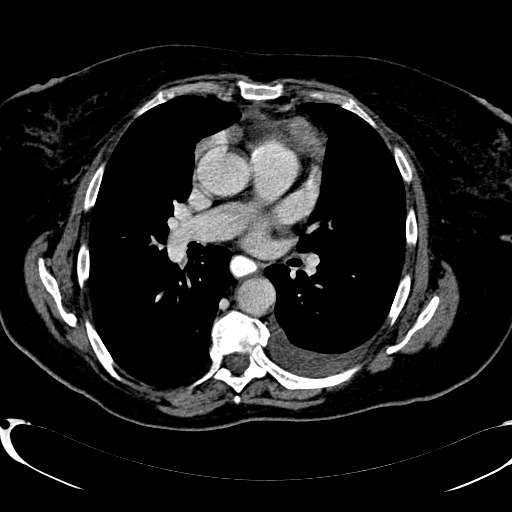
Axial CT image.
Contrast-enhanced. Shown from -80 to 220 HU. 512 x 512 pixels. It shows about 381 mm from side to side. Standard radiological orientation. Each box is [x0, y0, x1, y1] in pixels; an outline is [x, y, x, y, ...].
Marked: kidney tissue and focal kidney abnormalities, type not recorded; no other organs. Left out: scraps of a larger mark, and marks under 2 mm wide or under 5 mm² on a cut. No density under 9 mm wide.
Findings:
No kidney is on this slice, which lies roughly 12 cm above the level of the kidneys.